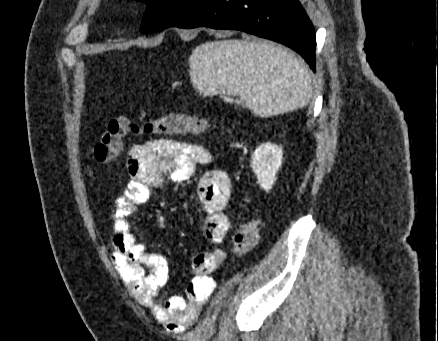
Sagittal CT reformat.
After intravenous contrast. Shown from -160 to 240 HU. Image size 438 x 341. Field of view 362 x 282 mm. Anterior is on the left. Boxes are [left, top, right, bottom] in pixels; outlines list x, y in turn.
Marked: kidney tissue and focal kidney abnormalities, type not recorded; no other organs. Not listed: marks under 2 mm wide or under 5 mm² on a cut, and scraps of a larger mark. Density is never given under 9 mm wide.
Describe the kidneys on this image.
Left kidney [248, 140, 286, 194].
No focal abnormality is marked in the left kidney on this image.